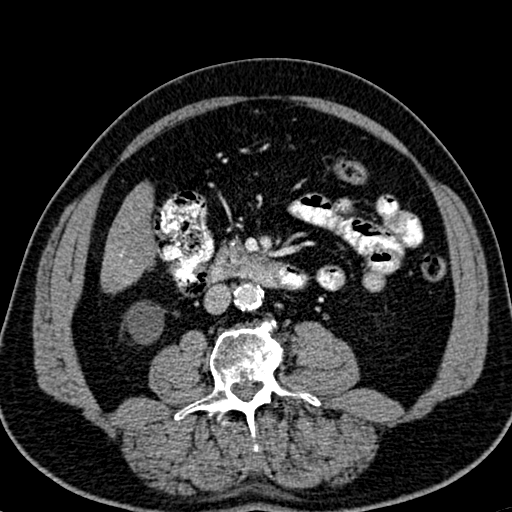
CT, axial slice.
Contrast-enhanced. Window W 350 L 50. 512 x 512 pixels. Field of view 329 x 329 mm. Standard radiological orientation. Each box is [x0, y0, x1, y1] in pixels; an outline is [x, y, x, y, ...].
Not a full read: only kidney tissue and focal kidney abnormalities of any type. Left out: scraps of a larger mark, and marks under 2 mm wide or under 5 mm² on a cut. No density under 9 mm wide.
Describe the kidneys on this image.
No right kidney tissue is outlined on this cut, only the abnormality. No left kidney on this image.
Abnormality of the right kidney, 28 mm, at [127, 301, 165, 345]; mean about 15 HU, near water density.